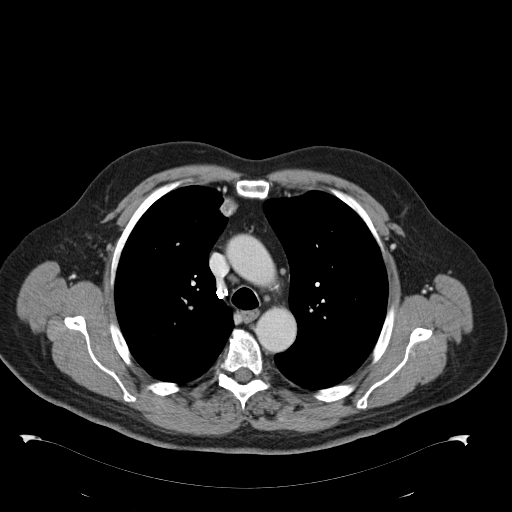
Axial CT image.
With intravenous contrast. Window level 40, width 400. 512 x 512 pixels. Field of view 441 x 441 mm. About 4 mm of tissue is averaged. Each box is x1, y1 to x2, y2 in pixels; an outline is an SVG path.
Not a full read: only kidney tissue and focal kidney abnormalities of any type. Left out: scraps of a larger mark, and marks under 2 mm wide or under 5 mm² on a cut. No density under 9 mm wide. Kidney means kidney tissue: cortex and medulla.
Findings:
This slice is about 16 cm above the level of the kidneys and shows no kidney.